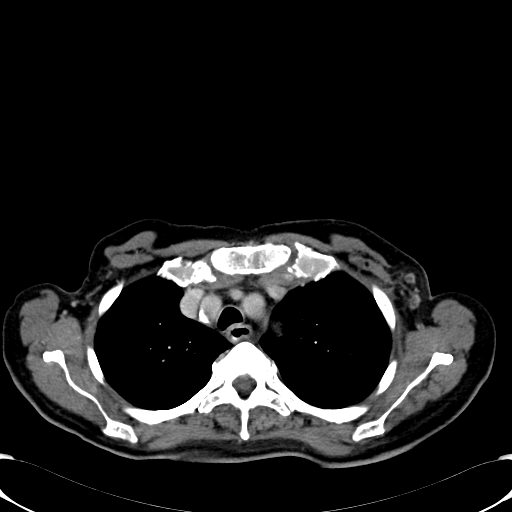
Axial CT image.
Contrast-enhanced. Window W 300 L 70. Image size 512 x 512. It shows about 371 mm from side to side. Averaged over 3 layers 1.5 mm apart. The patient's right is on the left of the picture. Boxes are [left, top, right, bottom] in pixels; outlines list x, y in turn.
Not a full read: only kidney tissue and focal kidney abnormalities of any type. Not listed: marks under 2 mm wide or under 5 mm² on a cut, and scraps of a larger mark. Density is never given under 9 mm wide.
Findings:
No kidney is on this slice, which lies roughly 24 cm above the level of the kidneys.